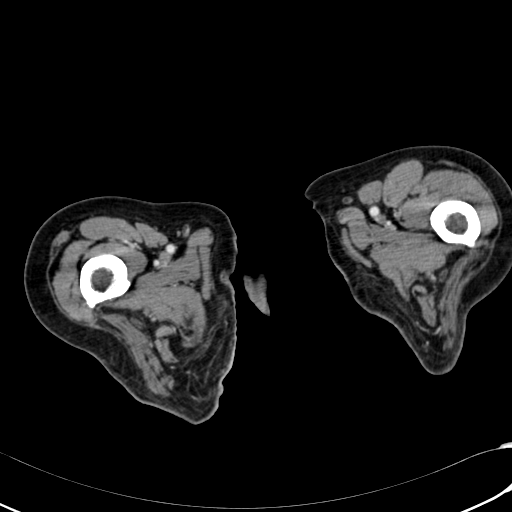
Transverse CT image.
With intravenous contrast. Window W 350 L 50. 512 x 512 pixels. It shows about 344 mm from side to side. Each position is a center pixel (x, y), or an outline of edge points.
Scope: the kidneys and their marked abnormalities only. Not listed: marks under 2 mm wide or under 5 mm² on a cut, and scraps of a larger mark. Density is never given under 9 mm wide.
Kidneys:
This slice is about 24 cm below the level of the kidneys and shows no kidney.